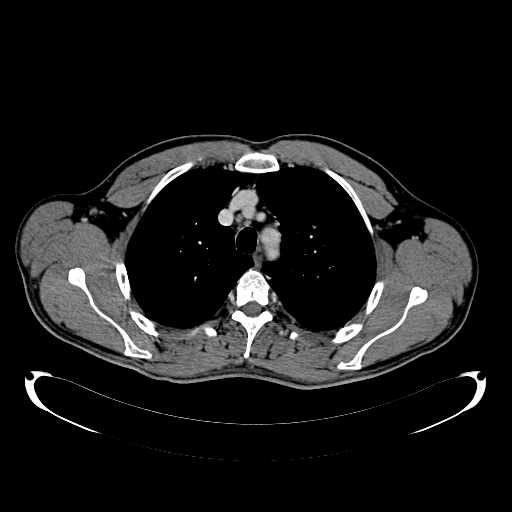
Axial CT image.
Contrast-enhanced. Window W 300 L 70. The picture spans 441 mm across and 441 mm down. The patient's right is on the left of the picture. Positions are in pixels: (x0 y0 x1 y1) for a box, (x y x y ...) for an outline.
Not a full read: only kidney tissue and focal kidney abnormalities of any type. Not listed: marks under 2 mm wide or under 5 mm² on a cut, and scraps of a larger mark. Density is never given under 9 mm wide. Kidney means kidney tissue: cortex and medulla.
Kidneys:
The slice lies above the level of the kidneys, by about 23 cm; no kidney tissue is cut.